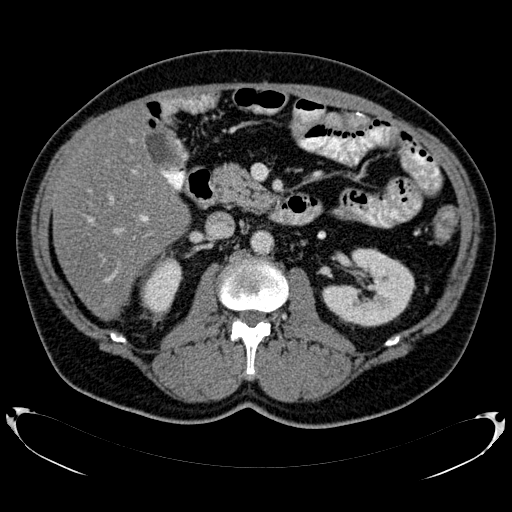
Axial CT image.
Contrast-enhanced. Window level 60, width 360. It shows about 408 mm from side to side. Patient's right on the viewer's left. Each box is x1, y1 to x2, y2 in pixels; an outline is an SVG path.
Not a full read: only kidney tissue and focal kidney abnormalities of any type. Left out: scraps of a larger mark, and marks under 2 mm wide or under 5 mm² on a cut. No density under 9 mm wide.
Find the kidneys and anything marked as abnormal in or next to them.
Right kidney tissue: outline M164 260L176 261L178 265L181 267L182 277L181 281L179 282L176 294L173 297L171 305L169 306L167 311L163 312L162 314H158L156 311H153L150 307L144 304L142 292L143 287L146 284L145 282L151 276L158 265H160Z, cut through its upper pole. Left kidney tissue: outline M356 250H374L391 259L398 261L412 274L414 279V289L406 309L393 319L378 326H364L351 323L334 313L328 307L324 299L325 289L332 286L352 287L358 291V296L361 301H362L365 298L368 299L374 296L375 293L372 289L375 282V279L368 271L358 266L354 262L352 253Z; the slice crosses its mid portion.
No abnormality is recorded in either kidney on this cut.